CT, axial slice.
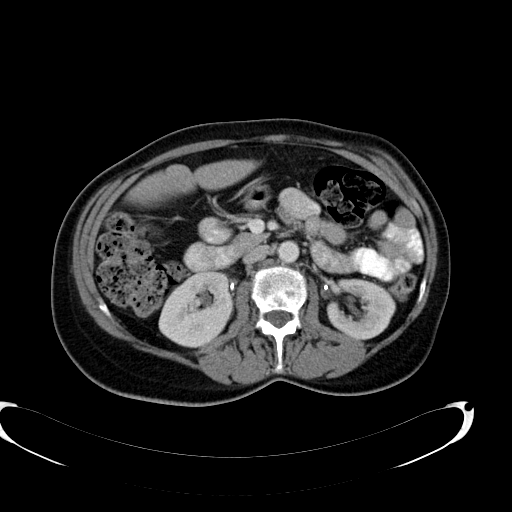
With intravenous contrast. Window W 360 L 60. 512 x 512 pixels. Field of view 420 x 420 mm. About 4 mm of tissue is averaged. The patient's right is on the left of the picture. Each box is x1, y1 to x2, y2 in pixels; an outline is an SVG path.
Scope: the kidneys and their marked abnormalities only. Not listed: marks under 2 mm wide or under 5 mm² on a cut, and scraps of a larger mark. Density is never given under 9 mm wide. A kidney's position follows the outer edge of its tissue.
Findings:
Right kidney tissue: x1=157 y1=270 x2=234 y2=349. Left kidney tissue: x1=326 y1=277 x2=398 y2=342.
No focal abnormality is marked in either kidney on this image.